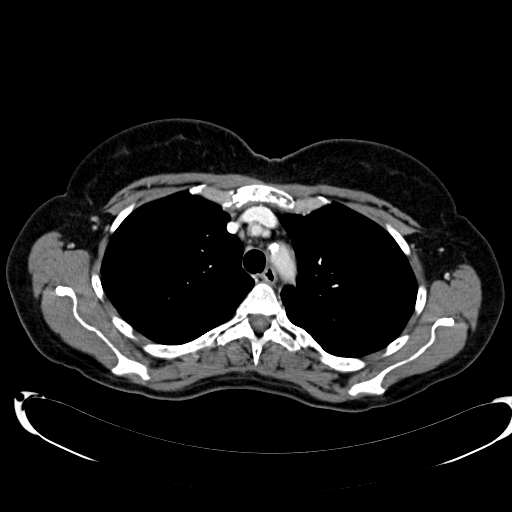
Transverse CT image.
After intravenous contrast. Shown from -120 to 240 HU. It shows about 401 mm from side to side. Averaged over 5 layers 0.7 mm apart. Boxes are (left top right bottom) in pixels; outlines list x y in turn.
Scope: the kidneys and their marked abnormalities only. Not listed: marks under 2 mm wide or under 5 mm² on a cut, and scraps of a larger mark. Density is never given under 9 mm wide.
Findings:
No kidney is on this slice, which lies about 21 cm above the level of the kidneys.